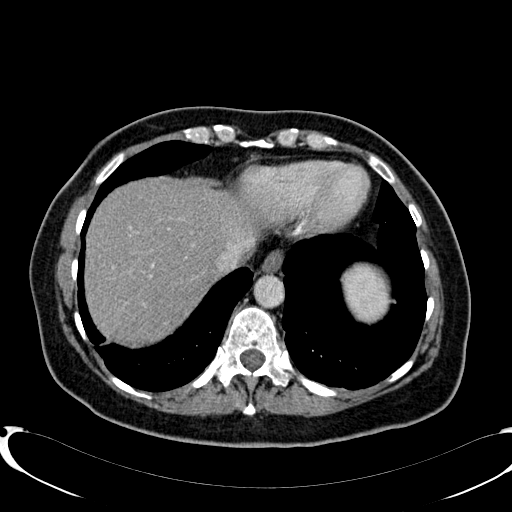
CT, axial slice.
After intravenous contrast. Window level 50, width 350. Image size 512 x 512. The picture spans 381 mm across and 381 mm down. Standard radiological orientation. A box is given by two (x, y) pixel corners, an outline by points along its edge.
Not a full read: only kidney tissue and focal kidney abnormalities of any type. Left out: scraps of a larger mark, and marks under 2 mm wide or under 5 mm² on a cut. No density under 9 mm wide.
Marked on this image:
This slice is about 4 cm above the level of the kidneys and shows no kidney.